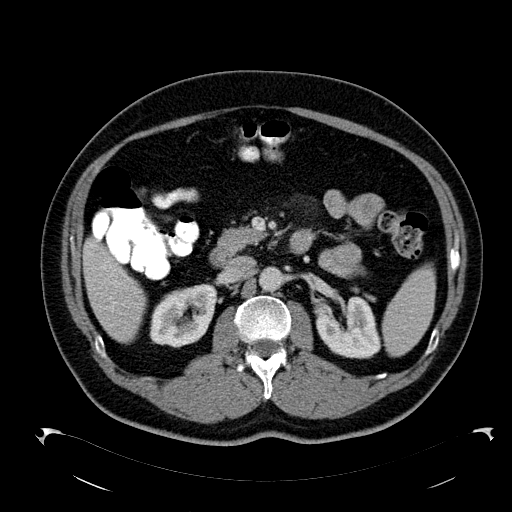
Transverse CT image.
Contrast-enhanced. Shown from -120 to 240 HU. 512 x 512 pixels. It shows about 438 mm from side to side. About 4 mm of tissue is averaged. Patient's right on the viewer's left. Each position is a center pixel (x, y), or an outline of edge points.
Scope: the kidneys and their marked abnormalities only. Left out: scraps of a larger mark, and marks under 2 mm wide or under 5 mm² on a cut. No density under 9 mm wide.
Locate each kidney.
Right kidney tissue: outline (198, 285) (211, 285) (215, 289) (216, 294) (217, 292) (214, 314) (205, 334) (200, 339) (192, 343) (183, 345) (181, 347) (172, 347) (167, 346) (169, 344) (168, 344) (158, 344) (154, 342) (151, 337) (151, 323) (158, 304) (168, 296) (181, 289) (188, 289). Left kidney tissue: outline (354, 297) (360, 297) (368, 304) (374, 317) (376, 334) (379, 339) (379, 351) (367, 358) (348, 358) (343, 355) (335, 353) (328, 347) (323, 337) (317, 330) (318, 315) (315, 313) (315, 309) (318, 307) (326, 307) (328, 309) (327, 314) (332, 319) (335, 320) (338, 325) (337, 328) (339, 330) (345, 333) (352, 332) (359, 325) (357, 324) (354, 317) (349, 312) (348, 309) (350, 299), cut through its middle third.
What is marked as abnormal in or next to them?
No focal abnormality is marked in either kidney on this image.